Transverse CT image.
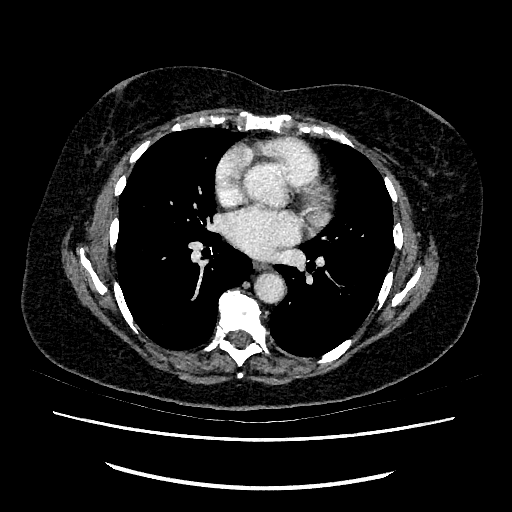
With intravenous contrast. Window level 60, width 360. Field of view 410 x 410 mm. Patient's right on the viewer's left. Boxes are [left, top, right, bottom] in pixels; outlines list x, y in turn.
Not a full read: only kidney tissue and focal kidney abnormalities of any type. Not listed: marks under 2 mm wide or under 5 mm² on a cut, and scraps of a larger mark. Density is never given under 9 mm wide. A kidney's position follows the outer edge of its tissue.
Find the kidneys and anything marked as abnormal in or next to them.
The slice lies above the level of the kidneys, by roughly 11 cm; no kidney tissue is cut.